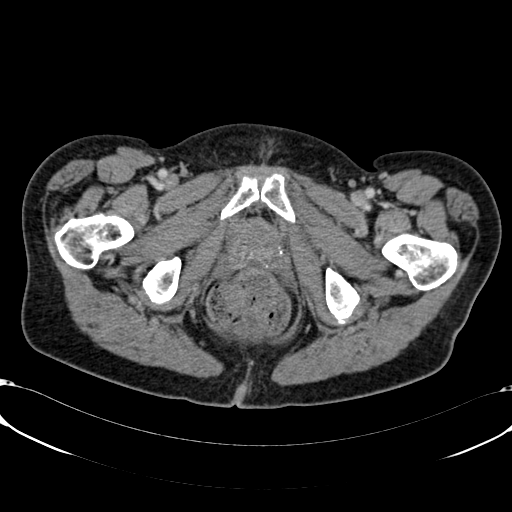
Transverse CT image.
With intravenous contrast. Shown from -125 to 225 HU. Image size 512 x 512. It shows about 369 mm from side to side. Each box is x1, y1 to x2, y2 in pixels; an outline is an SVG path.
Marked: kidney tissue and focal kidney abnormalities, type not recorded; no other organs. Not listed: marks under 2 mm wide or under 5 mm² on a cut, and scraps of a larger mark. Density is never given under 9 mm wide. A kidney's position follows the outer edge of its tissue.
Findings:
No kidney is on this slice, which lies roughly 19 cm below the level of the kidneys.